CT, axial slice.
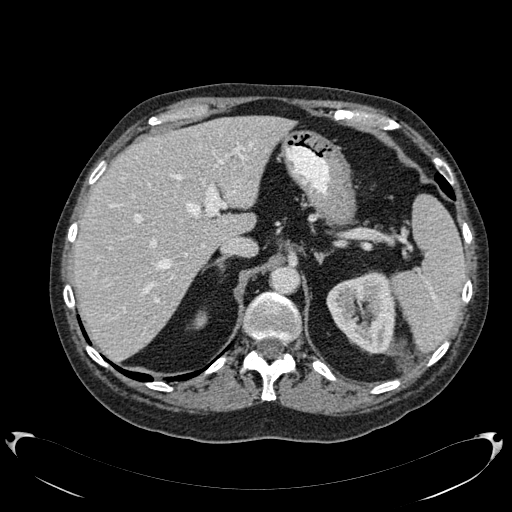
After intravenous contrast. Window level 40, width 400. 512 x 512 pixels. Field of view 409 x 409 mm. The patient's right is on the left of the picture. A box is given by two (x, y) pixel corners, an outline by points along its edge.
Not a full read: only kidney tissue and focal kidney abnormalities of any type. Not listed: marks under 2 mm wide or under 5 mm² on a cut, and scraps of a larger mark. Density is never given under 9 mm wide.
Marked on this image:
Right kidney tissue: outline (203, 310) (207, 310) (208, 312) (207, 323) (202, 328) (193, 328) (192, 327) (193, 319) (197, 316) (197, 314) (199, 312) (202, 312); the slice crosses its upper third. Left kidney tissue: outline (370, 274) (379, 274) (383, 276) (391, 291) (394, 306) (394, 322) (392, 328) (393, 335) (390, 340) (394, 344) (387, 349) (387, 352) (368, 352) (353, 343) (335, 323) (333, 316) (327, 305) (327, 297) (329, 293) (335, 287) (343, 284) (340, 282) (352, 280) (356, 277) (363, 277).
- The left kidney has an abnormality of 23 x 15 mm, posterolateral part, outline (393, 344) (402, 344) (404, 346) (406, 346) (406, 348) (411, 357) (411, 363) (407, 370) (402, 368) (398, 361) (394, 357) (390, 354) (388, 354) (387, 348); average density 10 HU, lower than the kidney tissue beside it (about 130 HU).
The right kidney shows no marked abnormality here.